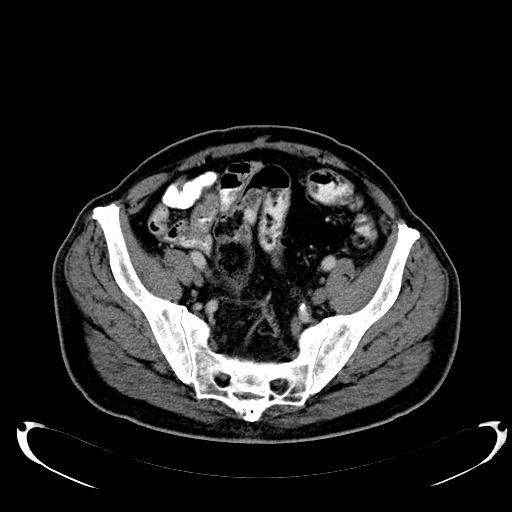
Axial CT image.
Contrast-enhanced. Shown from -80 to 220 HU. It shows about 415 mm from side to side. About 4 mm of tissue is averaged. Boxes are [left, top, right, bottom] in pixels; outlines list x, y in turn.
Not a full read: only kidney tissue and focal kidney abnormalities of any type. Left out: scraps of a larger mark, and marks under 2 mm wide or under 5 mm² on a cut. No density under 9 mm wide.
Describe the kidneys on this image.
This slice is about 9 cm below the level of the kidneys and shows no kidney.